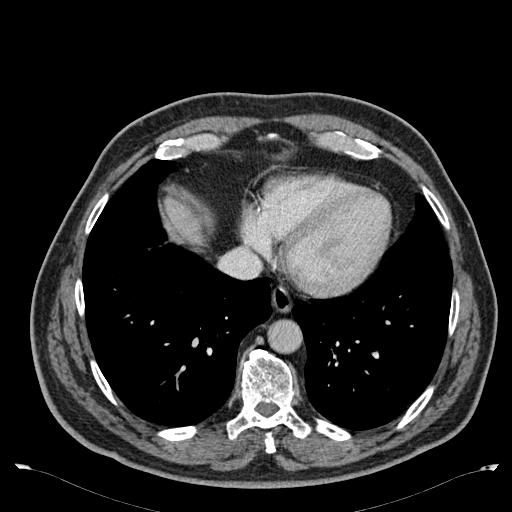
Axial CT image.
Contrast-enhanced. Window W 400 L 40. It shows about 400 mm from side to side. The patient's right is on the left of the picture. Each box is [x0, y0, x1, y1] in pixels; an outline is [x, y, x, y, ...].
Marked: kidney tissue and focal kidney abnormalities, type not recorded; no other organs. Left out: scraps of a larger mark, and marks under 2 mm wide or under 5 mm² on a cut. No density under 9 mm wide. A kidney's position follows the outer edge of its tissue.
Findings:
The slice lies above the level of the kidneys, by about 6 cm; no kidney tissue is cut.